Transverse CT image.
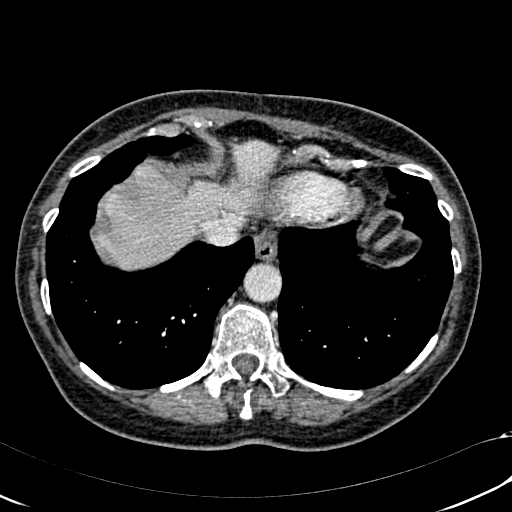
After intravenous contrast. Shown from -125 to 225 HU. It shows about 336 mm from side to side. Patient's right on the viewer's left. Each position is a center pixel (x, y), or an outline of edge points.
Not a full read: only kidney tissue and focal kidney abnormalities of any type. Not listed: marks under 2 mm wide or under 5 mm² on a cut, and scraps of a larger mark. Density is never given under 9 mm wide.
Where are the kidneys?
This slice is about 4 cm above the level of the kidneys and shows no kidney.
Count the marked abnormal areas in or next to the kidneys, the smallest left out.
None.